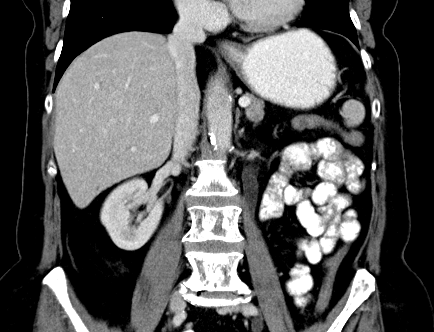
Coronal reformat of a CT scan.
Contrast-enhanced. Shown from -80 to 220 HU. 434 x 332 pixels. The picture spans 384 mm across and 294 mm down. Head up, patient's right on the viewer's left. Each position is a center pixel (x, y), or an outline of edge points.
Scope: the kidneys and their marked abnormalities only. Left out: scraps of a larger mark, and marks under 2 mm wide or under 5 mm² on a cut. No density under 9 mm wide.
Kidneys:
Right kidney tissue: outline (134, 178) (142, 178) (146, 181) (147, 197) (156, 198) (161, 201) (163, 204) (163, 211) (158, 225) (148, 241) (139, 249) (131, 252) (121, 249) (115, 244) (102, 223) (101, 211) (108, 195) (115, 188) (124, 182). The left kidney is not seen on this cut.
No focal abnormality is marked in the right kidney on this image.